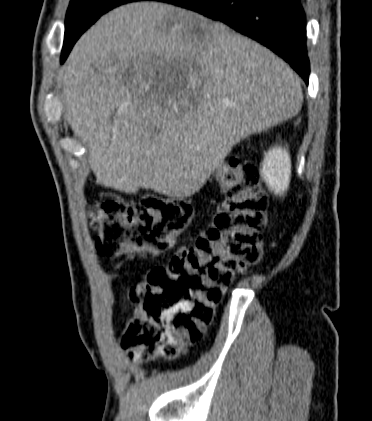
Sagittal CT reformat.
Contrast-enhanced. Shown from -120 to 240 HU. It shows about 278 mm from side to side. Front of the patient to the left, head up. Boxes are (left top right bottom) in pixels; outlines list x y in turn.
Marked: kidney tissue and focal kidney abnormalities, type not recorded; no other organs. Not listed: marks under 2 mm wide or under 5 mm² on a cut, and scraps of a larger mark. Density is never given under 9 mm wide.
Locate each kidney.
Right kidney tissue: (258 146 294 197).
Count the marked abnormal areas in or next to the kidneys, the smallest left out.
None.
No focal abnormality is marked in the right kidney on this image.